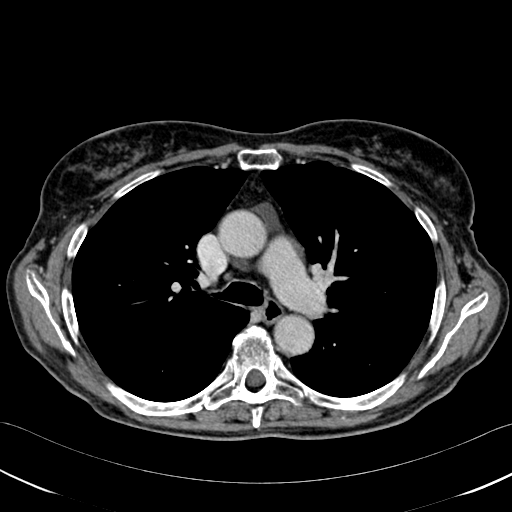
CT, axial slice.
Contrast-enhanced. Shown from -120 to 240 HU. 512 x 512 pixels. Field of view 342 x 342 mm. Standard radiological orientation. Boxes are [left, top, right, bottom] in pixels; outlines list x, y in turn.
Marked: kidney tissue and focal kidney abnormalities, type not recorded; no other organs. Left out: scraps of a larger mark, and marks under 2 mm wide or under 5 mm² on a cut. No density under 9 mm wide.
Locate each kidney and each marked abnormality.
This slice is roughly 17 cm above the level of the kidneys and shows no kidney.